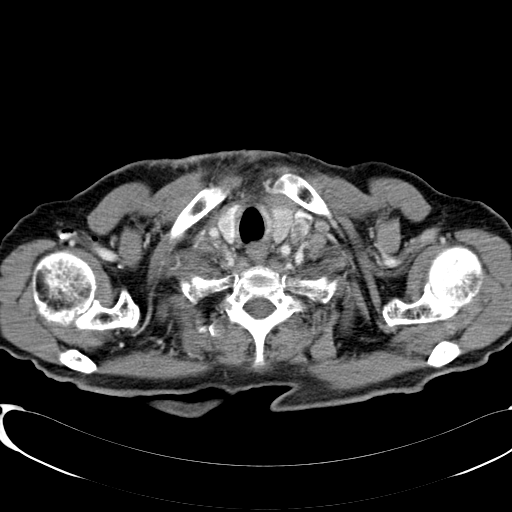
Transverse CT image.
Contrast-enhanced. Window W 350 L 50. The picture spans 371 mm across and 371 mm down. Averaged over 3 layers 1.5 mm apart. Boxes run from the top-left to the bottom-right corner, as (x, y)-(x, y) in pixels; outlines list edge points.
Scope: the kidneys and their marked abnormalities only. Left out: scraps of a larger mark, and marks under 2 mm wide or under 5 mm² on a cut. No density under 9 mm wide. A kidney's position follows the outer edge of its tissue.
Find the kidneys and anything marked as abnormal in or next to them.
No kidney is on this slice, which lies roughly 24 cm above the level of the kidneys.